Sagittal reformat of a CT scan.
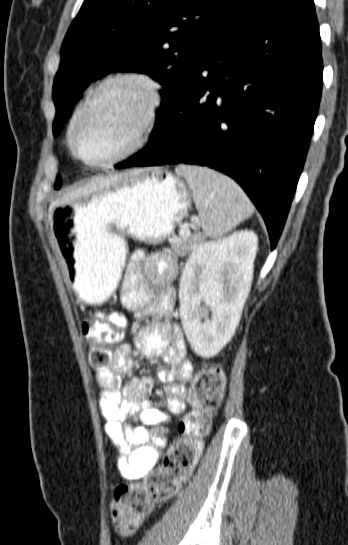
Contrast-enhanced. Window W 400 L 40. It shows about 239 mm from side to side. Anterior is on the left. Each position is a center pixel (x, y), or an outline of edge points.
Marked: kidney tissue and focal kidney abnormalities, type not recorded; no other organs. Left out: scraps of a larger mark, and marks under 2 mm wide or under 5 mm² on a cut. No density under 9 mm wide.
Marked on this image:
Left kidney tissue: outline (239, 230) (250, 230) (257, 234) (259, 239) (256, 248) (254, 261) (253, 282) (248, 298) (245, 301) (244, 309) (240, 318) (240, 323) (227, 345) (215, 357) (209, 357) (206, 359) (204, 357) (198, 357) (193, 352) (193, 350) (190, 347) (189, 341) (184, 334) (181, 325) (180, 314) (178, 312) (178, 307) (180, 305) (180, 301) (178, 299) (178, 287) (183, 269) (187, 261) (201, 243) (205, 241) (216, 241) (224, 236) (227, 236).
No focal abnormality is recorded in the left kidney on this cut.